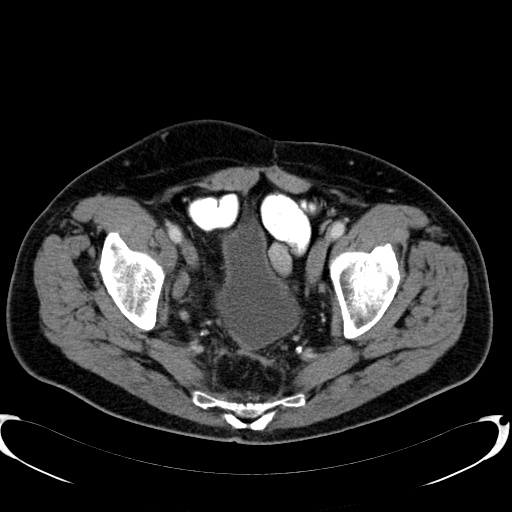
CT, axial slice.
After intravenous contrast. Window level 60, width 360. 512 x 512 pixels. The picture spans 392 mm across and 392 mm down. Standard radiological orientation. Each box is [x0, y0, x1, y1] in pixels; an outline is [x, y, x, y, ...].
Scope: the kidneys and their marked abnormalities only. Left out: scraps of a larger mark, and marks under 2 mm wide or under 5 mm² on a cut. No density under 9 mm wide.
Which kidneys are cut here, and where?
The slice lies below the level of the kidneys, by about 11 cm; no kidney tissue is cut.
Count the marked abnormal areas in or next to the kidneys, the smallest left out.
None.